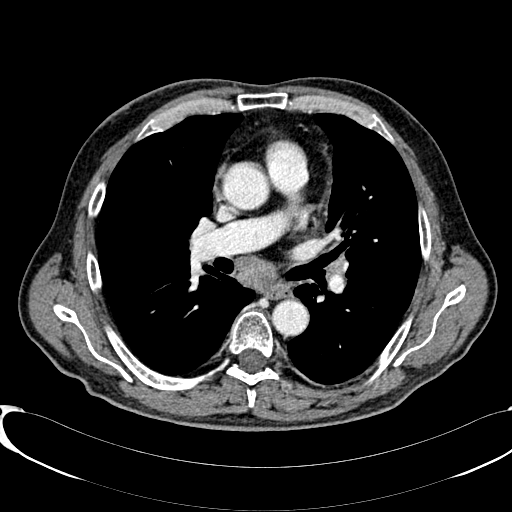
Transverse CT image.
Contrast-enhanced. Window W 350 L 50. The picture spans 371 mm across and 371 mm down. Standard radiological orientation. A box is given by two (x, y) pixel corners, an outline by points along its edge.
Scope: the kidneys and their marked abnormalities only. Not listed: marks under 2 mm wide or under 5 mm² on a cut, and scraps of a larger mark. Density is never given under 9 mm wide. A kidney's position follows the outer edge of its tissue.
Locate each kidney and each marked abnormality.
No kidney is on this slice, which lies roughly 13 cm above the level of the kidneys.